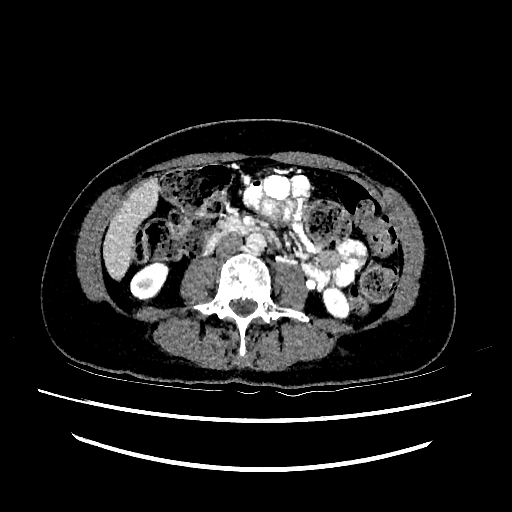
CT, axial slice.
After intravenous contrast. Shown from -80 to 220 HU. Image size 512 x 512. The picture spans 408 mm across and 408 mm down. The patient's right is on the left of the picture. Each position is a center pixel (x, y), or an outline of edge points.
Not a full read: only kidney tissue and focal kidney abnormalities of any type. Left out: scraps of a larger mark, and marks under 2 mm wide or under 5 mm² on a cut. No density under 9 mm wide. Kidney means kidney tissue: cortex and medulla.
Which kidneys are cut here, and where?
Right kidney tissue: outline (155, 263) (162, 263) (168, 266) (169, 273) (166, 280) (160, 291) (153, 297) (147, 299) (139, 299) (131, 291) (130, 287) (131, 280) (134, 275) (143, 268); the slice crosses its lower pole. Left kidney tissue: outline (328, 289) (336, 289) (341, 291) (346, 296) (350, 311) (347, 316) (343, 318) (337, 317) (330, 313) (324, 300) (324, 292), cut through its lower pole.
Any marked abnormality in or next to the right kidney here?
No. No focal abnormality is marked in the right kidney on this image.
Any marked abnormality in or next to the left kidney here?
No. No abnormality is recorded in the left kidney on this cut.